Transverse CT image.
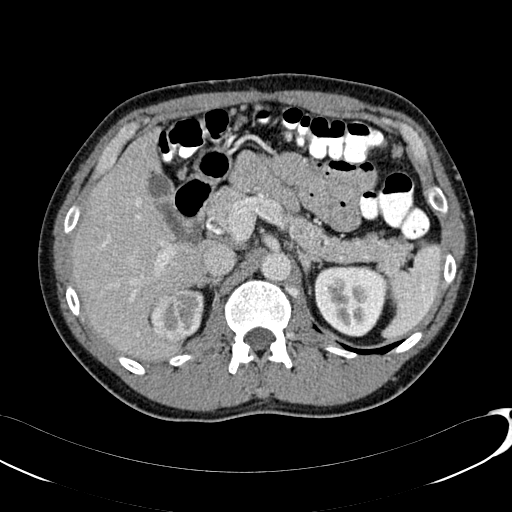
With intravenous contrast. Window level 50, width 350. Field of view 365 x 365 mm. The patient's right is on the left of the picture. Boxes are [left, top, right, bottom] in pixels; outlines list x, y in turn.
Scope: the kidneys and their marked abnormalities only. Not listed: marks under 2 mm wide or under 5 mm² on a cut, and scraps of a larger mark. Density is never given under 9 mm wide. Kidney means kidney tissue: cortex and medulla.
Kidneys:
Right kidney [149, 288, 205, 343], at the level of its upper pole. The left renal parenchyma is at [313, 265, 389, 339]; the slice crosses its upper pole.
No focal abnormality is marked in either kidney on this image.